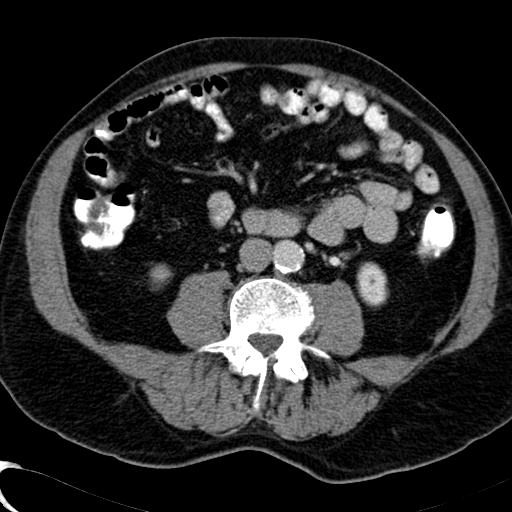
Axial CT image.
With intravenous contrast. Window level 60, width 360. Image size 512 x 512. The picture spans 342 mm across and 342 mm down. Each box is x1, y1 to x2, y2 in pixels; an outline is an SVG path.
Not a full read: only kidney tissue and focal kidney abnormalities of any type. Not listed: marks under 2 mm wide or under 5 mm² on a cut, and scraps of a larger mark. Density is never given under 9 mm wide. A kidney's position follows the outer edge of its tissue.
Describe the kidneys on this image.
Right kidney tissue: outline M160 263H165L171 269V277L168 279V281H155L151 277V271L153 270L154 266L159 265Z, at the level of its lower pole. Left kidney tissue: outline M364 262L377 263L380 266V268L385 272L386 286L388 287V298L383 304L380 305L367 304L362 299L361 294L359 293L358 272L359 268Z, at the level of its lower pole.
The right kidney shows no marked lesion here.